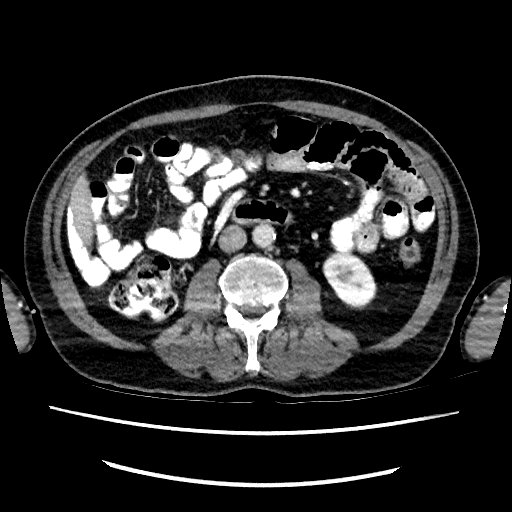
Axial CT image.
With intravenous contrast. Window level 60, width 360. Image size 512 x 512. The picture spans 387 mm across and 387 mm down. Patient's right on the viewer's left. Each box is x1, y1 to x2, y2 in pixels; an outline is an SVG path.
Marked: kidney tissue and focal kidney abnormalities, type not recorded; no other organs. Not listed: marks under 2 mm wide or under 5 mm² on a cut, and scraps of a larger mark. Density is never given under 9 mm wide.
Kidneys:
The right kidney is not seen on this cut. Left kidney x1=321 y1=252 x2=378 y2=308; the slice crosses its lower pole.
No lesion is recorded in the left kidney on this cut.